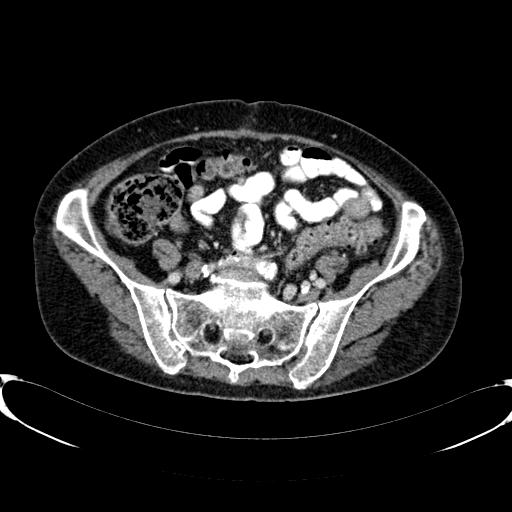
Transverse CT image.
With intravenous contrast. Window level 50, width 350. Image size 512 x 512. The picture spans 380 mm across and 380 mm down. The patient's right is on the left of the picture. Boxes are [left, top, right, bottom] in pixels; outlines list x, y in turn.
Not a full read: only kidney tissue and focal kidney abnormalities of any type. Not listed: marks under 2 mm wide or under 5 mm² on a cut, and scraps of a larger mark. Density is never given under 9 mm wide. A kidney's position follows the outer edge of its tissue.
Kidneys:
No kidney is on this slice, which lies about 4 cm below the level of the kidney.